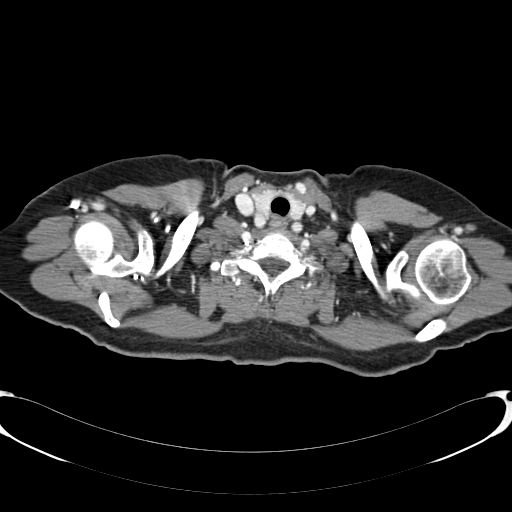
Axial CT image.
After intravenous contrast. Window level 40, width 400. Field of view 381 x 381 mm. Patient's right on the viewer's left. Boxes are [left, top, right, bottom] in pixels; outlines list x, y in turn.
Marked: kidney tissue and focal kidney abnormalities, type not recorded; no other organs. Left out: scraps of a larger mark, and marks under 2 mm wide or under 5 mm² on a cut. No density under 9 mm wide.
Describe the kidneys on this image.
The slice lies above the level of the kidneys, by about 21 cm; no kidney tissue is cut.